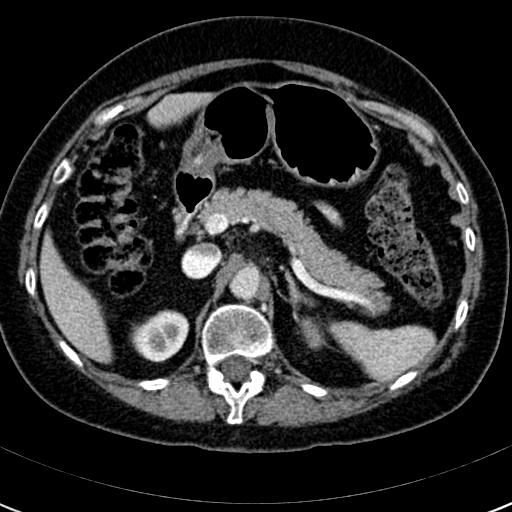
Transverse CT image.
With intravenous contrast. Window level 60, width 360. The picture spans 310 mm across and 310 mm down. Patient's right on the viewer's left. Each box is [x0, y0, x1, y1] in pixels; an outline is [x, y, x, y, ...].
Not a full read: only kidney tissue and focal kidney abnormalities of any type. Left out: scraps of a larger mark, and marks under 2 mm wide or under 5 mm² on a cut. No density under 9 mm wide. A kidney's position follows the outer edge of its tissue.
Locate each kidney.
Right kidney tissue: [131, 309, 191, 363], at the level of its upper third. The left renal parenchyma is at [299, 317, 325, 351], cut through its upper third.
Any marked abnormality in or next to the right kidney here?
No. No focal abnormality is marked in the right kidney on this image.
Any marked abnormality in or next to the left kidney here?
No. No focal abnormality is marked in the left kidney on this image.